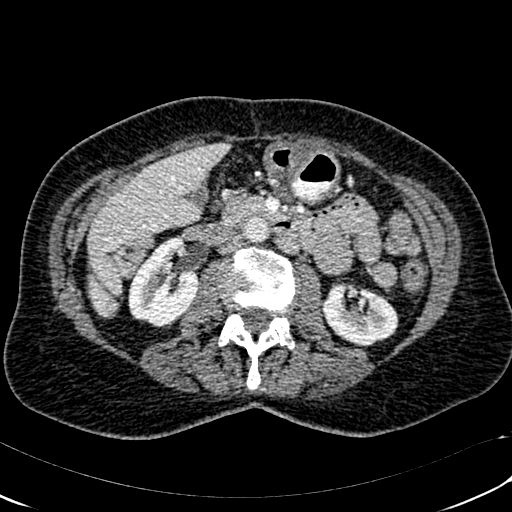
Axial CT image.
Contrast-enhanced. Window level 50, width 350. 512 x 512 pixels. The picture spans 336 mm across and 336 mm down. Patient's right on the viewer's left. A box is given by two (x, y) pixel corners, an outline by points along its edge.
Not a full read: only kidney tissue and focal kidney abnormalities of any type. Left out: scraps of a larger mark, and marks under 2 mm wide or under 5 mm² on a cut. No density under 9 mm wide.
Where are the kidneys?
Right kidney tissue: (127, 236)-(200, 329), at the level of its interpolar region. Left kidney (321, 284)-(400, 348).
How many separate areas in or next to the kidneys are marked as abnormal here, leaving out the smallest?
None.
No focal abnormality is marked in either kidney on this image.